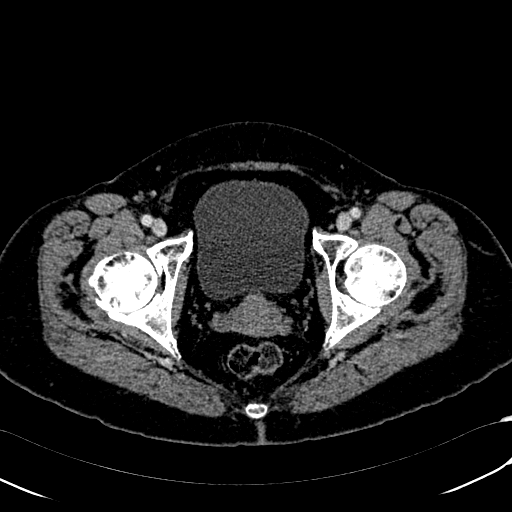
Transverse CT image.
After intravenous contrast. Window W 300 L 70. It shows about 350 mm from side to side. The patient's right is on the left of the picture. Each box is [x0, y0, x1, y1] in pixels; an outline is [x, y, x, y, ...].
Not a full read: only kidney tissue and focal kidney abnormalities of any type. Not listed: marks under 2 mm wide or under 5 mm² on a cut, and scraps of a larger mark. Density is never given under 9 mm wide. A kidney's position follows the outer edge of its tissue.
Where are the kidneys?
This slice is about 15 cm below the level of the kidneys and shows no kidney.
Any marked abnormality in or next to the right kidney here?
No.
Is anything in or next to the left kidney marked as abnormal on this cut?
No.